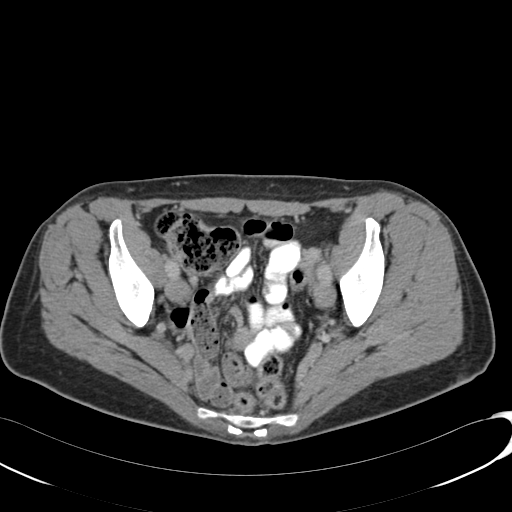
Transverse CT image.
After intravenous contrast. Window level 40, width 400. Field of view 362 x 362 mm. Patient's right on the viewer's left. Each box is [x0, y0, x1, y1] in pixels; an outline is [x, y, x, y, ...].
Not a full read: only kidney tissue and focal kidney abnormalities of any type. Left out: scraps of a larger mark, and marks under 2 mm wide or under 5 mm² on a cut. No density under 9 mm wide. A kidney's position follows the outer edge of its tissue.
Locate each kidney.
No kidney is on this slice, which lies about 14 cm below the level of the kidneys.
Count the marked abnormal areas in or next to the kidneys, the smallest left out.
None.